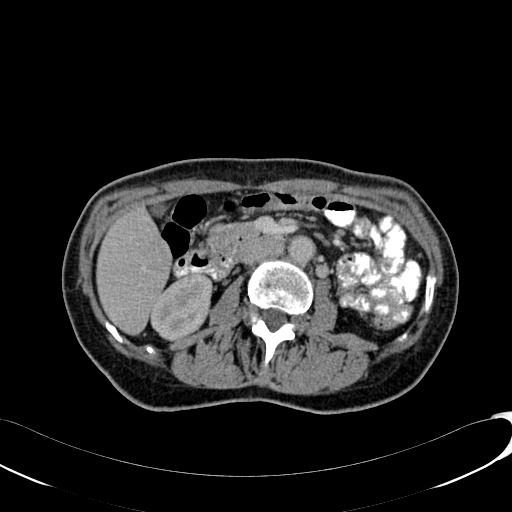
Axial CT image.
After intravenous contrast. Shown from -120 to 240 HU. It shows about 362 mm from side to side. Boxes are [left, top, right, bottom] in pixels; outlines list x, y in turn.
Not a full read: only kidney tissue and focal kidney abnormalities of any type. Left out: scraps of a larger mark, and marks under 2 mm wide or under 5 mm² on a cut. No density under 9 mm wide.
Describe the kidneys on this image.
Right kidney tissue: [149, 272, 214, 343]; the slice crosses its lower pole. The left kidney ends at about this level.
No focal lesion is recorded in the right kidney on this cut.